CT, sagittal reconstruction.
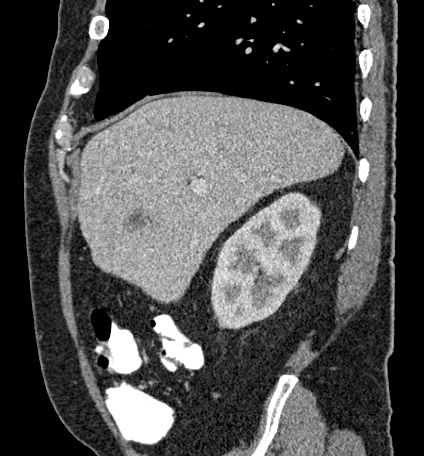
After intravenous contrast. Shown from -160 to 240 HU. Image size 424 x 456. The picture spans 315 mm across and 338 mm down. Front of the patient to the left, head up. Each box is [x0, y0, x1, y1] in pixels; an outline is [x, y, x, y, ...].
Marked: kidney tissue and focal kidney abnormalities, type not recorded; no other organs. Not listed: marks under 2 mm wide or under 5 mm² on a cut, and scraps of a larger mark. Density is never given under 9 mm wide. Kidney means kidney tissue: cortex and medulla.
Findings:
Right kidney tissue: outline [293, 192, 298, 192, 307, 197, 314, 205, 316, 205, 320, 211, 319, 229, 316, 234, 314, 250, 308, 262, 308, 267, 297, 283, 297, 286, 287, 296, 284, 302, 281, 304, 281, 306, 271, 316, 261, 321, 254, 322, 238, 330, 230, 330, 228, 328, 222, 327, 214, 314, 213, 304, 211, 302, 211, 284, 213, 281, 215, 268, 217, 266, 218, 256, 223, 244, 229, 237, 243, 226, 246, 221, 249, 220, 263, 208, 272, 204, 277, 199].
The right kidney shows no marked focal lesion here.